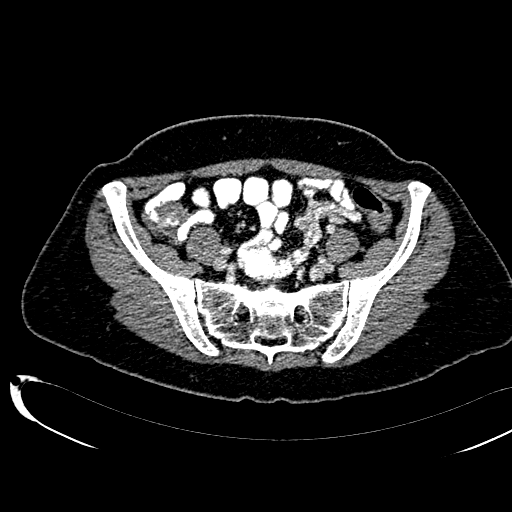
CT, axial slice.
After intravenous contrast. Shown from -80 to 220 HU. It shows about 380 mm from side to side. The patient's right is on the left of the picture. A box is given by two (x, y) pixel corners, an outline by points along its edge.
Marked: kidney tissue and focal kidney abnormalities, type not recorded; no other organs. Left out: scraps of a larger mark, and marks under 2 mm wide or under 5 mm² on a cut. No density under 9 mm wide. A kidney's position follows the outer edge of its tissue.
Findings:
This slice is about 8 cm below the level of the kidneys and shows no kidney.